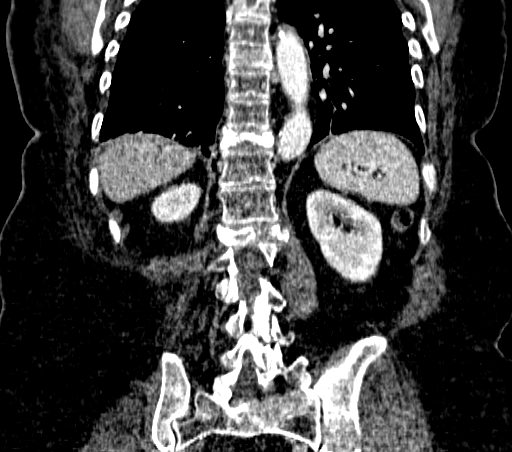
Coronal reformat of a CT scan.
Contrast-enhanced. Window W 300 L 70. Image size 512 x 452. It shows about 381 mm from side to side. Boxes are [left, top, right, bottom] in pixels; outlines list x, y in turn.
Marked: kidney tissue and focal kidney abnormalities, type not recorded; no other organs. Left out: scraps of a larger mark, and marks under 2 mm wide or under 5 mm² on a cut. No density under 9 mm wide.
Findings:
The right renal parenchyma is at [150, 181, 203, 226]. Left kidney [304, 186, 384, 284].
No lesion is recorded in either kidney on this cut.